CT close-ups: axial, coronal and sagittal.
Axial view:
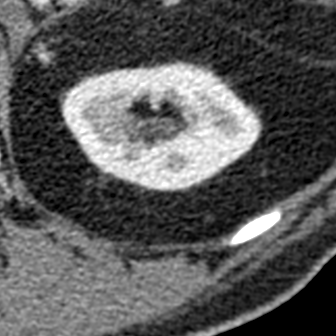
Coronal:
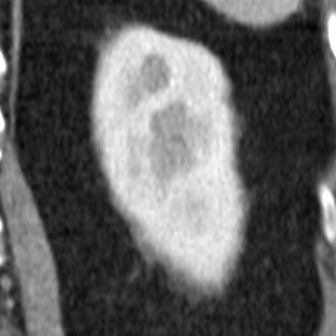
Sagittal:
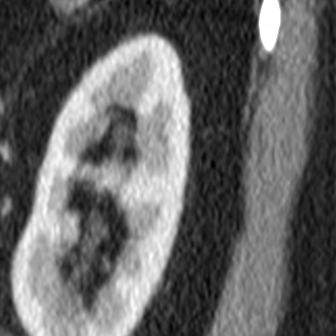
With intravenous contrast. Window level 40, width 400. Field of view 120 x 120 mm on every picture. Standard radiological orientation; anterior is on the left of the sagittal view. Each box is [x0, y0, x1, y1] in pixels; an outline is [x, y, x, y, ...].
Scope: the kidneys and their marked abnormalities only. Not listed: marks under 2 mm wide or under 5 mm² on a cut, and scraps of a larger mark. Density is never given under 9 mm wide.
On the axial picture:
Left kidney tissue: outline [173, 62, 193, 64, 195, 68, 204, 68, 214, 73, 218, 79, 222, 79, 223, 82, 230, 87, 245, 104, 248, 105, 252, 111, 252, 115, 258, 119, 258, 137, 256, 139, 256, 143, 254, 143, 239, 160, 235, 160, 230, 166, 221, 168, 213, 177, 209, 177, 207, 181, 203, 181, 197, 185, 191, 185, 189, 189, 174, 189, 172, 191, 144, 189, 142, 185, 122, 181, 119, 177, 114, 177, 102, 172, 102, 170, 96, 166, 90, 158, 88, 158, 83, 147, 79, 145, 77, 139, 73, 137, 69, 127, 64, 122, 62, 103, 64, 101, 65, 94, 72, 87, 76, 87, 80, 83, 84, 83, 86, 79, 98, 77, 100, 73, 107, 73, 113, 70, 159, 68, 161, 64, 171, 64], cut through its upper pole.
| Finding and side | Description | Size on this cut | Attenuation | Position |
|---|---|---|---|---|
| focal abnormality, left kidney | posterior part | 8 by 7 mm | - | [164, 152, 191, 176] |
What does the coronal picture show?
Left kidney tissue: outline [136, 26, 141, 26, 149, 30, 155, 30, 165, 37, 180, 39, 202, 48, 219, 65, 228, 86, 228, 102, 231, 106, 235, 124, 234, 168, 242, 191, 242, 227, 240, 242, 234, 259, 229, 264, 224, 277, 215, 283, 204, 283, 198, 279, 192, 278, 186, 271, 178, 270, 163, 254, 155, 253, 152, 247, 141, 236, 135, 223, 127, 216, 118, 203, 112, 193, 107, 179, 107, 172, 104, 167, 99, 137, 95, 129, 95, 90, 98, 86, 103, 56, 112, 43, 124, 31].
| Finding and side | Description | Size on this cut | Attenuation | Position |
|---|---|---|---|---|
| focal abnormality, left kidney | upper pole | 8 by 6 mm | - | [165, 97, 190, 116] |
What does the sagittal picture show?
Left kidney tissue: outline [144, 34, 152, 34, 162, 38, 173, 48, 181, 62, 184, 89, 189, 98, 189, 171, 185, 176, 183, 205, 180, 218, 177, 222, 174, 242, 165, 267, 161, 273, 159, 283, 154, 289, 150, 300, 145, 305, 141, 317, 130, 335, 29, 335, 21, 323, 18, 309, 13, 302, 10, 273, 14, 255, 18, 250, 21, 236, 29, 224, 29, 219, 35, 206, 38, 174, 45, 159, 48, 141, 52, 135, 55, 121, 61, 114, 62, 107, 72, 91, 84, 79, 86, 74, 92, 70, 95, 64, 100, 62, 105, 56, 110, 54, 127, 39, 136, 38].
| Finding and side | Description | Size on this cut | Attenuation | Position |
|---|---|---|---|---|
| focal abnormality, left kidney | posterior upper pole | 7 by 7 mm | - | [151, 95, 175, 116] |
The focal abnormality at [164, 152, 191, 176] (axial), [165, 97, 190, 116] (coronal) and [151, 95, 175, 116] (sagittal) is one and the same: left kidney, posterior upper pole, 8 mm wide, 7 mm deep and 6 mm tall on these cuts.